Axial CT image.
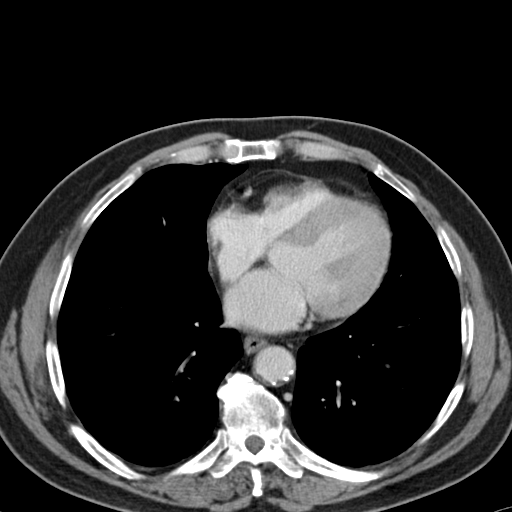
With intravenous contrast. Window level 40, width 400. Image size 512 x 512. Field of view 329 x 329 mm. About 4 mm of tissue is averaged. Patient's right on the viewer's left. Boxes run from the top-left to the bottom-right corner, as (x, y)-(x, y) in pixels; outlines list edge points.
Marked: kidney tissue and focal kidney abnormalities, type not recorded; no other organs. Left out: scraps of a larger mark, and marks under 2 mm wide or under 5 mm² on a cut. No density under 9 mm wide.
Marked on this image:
No kidney is on this slice, which lies about 7 cm above the level of the kidneys.